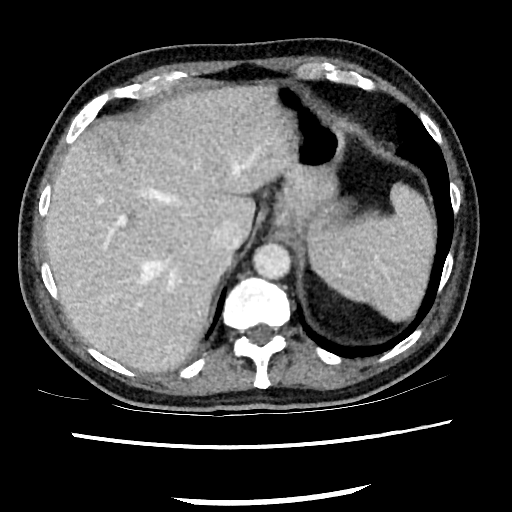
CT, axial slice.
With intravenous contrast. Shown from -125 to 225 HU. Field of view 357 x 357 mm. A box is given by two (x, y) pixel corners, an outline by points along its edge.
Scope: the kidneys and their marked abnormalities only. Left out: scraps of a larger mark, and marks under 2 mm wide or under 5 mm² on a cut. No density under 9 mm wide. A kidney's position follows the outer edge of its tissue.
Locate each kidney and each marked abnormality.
The slice lies above the level of the kidneys, by less than 3 cm; no kidney tissue is cut.